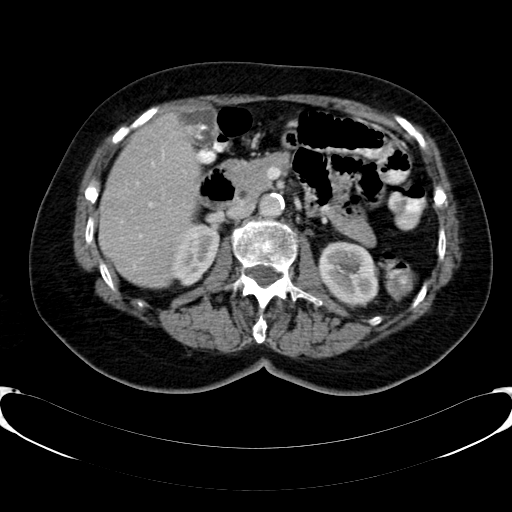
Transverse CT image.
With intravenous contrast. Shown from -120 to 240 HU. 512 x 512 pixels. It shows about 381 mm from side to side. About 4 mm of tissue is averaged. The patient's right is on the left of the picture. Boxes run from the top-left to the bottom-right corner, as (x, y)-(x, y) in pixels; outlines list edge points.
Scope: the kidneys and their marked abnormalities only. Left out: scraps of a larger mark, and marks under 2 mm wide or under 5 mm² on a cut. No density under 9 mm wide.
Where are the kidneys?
Right kidney tissue: outline (192, 226) (206, 226) (210, 229) (213, 229) (218, 233) (220, 242) (213, 263) (211, 263) (201, 277) (191, 284) (182, 284) (181, 279) (174, 274) (175, 250) (185, 233), cut through its upper pole. Left kidney tissue: outline (338, 241) (345, 241) (366, 249) (373, 260) (377, 272) (378, 292) (372, 299) (365, 303) (354, 304) (341, 300) (328, 288) (324, 279) (322, 283) (321, 273) (319, 269) (320, 257) (322, 256) (323, 252) (329, 247) (330, 244), at the level of its lower pole.
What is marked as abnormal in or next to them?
No abnormality is recorded in the left kidney on this cut.